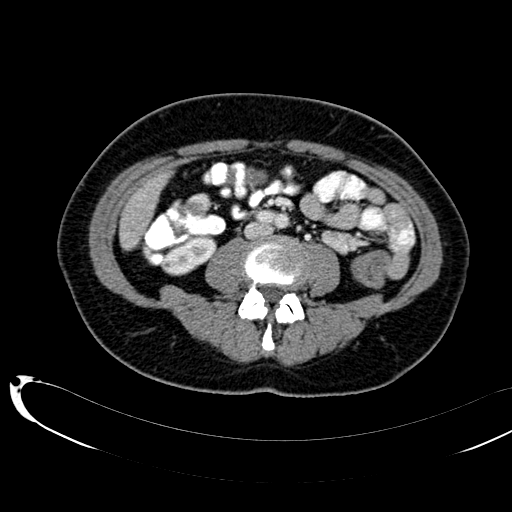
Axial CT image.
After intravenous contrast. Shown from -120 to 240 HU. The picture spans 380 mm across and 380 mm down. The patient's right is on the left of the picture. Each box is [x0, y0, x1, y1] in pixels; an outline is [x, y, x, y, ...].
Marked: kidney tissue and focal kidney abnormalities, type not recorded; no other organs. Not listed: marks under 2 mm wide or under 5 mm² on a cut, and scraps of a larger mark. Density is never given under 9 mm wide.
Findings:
Right kidney tissue: [161, 236, 217, 276], cut through its lower third. No left kidney on this image.
The right kidney shows no marked abnormality here.